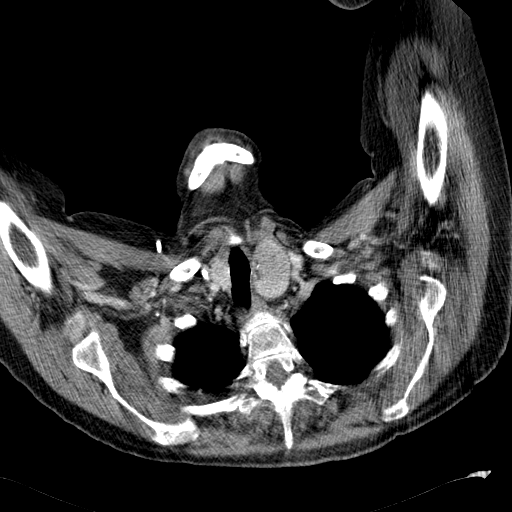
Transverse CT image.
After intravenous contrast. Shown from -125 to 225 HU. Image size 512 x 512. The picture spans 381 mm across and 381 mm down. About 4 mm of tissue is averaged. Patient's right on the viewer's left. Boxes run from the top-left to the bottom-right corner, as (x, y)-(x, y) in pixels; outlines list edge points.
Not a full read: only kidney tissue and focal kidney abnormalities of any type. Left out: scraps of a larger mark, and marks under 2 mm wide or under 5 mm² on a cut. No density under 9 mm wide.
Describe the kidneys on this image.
The slice lies above the level of the kidneys, by about 19 cm; no kidney tissue is cut.